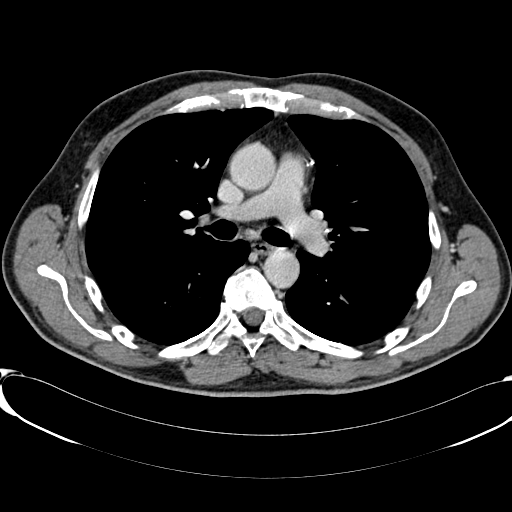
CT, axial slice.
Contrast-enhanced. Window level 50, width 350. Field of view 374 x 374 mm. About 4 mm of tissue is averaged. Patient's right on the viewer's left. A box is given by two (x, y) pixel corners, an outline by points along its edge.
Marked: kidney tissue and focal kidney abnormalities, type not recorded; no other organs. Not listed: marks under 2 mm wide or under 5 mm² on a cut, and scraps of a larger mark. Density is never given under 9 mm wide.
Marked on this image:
This slice is roughly 15 cm above the level of the kidneys and shows no kidney.